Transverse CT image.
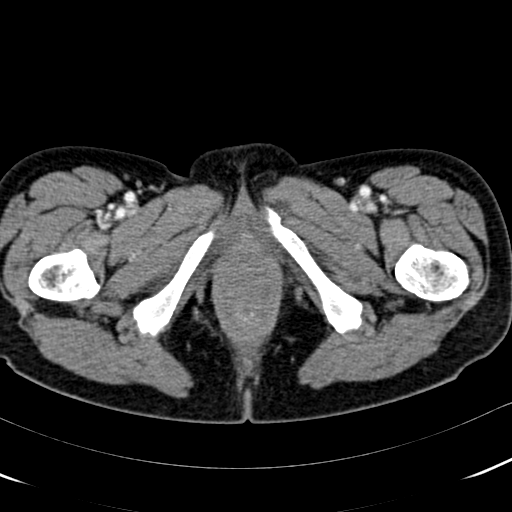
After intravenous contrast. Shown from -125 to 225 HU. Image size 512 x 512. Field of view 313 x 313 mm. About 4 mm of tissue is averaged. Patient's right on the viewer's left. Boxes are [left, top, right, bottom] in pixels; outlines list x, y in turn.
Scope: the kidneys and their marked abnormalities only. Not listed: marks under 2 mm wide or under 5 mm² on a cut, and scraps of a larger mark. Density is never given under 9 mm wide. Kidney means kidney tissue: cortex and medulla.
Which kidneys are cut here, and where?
The slice lies below the level of the kidneys, by about 22 cm; no kidney tissue is cut.
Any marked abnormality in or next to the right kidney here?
No.
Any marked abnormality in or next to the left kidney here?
No.